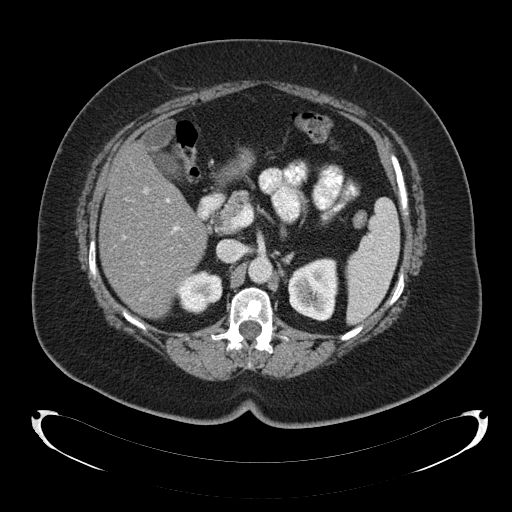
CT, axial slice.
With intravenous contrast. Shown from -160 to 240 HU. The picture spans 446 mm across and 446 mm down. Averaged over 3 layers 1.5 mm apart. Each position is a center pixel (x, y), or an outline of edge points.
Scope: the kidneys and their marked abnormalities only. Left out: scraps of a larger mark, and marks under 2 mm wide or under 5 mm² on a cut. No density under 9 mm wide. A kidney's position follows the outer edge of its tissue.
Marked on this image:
Right kidney tissue: outline (202, 272) (207, 272) (212, 276) (216, 276) (220, 279) (220, 284) (222, 285) (222, 294) (220, 295) (218, 300) (214, 302) (209, 302) (203, 310) (187, 310) (183, 307) (183, 302) (181, 301) (179, 294) (179, 286) (185, 280); the slice crosses its upper pole. Left kidney tissue: outline (320, 259) (332, 259) (335, 263) (336, 283) (338, 285) (336, 286) (336, 294) (334, 297) (334, 310) (331, 317) (325, 321) (319, 321) (304, 316) (296, 311) (290, 304) (289, 297) (290, 279) (292, 278) (294, 272) (301, 269) (305, 265) (319, 261); the slice crosses its upper pole.
[{"finding": "lesion", "kidney": "left", "site": "posteromedial part", "size": "10 x 8 mm", "location": "center (306, 301)"}]
The right kidney shows no marked lesion here.